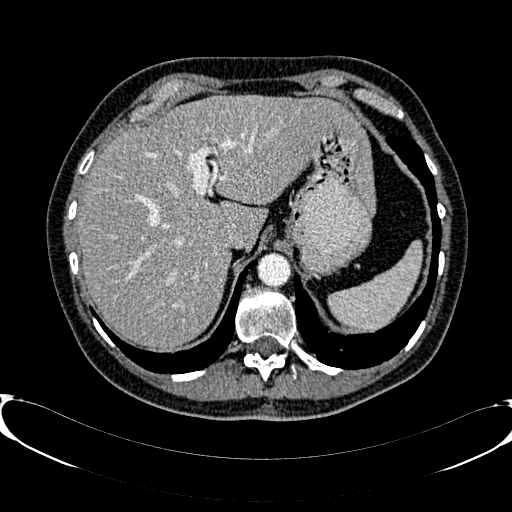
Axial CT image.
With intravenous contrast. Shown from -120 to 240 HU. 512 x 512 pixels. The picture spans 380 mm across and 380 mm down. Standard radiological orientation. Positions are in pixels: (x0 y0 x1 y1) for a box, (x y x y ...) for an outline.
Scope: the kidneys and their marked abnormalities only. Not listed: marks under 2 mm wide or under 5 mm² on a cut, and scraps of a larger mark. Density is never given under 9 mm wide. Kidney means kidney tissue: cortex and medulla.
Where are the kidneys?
The slice lies above the level of the kidneys, by about 4 cm; no kidney tissue is cut.
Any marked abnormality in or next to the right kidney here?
No.
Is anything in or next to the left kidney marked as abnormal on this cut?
No.